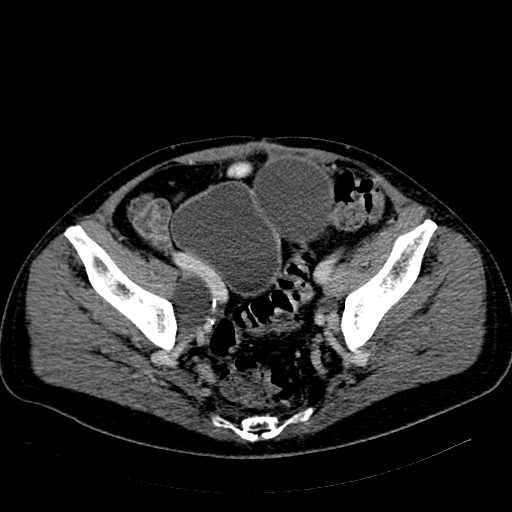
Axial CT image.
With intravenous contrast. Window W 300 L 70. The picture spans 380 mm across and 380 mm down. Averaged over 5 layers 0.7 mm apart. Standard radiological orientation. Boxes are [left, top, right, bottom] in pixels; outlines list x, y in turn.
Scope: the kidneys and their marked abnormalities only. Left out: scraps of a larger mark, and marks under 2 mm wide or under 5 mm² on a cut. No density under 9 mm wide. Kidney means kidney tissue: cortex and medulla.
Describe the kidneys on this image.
This slice is roughly 10 cm below the level of the kidneys and shows no kidney.